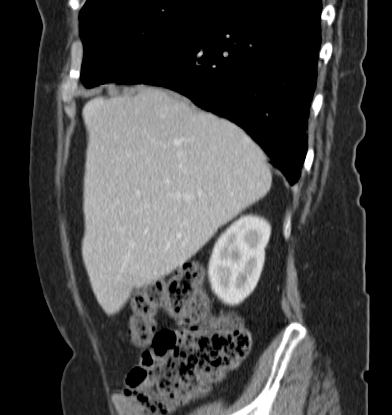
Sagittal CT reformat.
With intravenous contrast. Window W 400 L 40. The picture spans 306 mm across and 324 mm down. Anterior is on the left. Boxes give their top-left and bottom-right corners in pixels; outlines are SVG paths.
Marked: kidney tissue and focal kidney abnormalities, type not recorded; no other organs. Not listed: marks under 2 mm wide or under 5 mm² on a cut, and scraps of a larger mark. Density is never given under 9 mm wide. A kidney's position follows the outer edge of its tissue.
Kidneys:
The right renal parenchyma is at x1=206 y1=213 x2=272 y2=307.
The right kidney shows no marked focal lesion here.